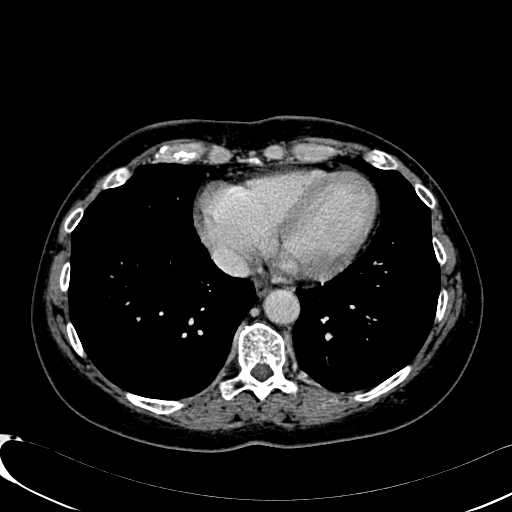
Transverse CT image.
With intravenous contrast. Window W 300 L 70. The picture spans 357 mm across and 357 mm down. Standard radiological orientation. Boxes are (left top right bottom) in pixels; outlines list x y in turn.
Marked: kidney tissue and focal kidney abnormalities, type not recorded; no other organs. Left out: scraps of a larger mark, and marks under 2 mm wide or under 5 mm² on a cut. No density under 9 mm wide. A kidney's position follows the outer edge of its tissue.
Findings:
This slice is about 7 cm above the level of the kidneys and shows no kidney.